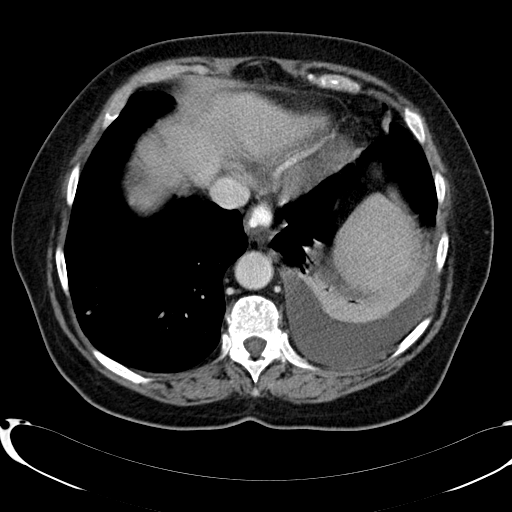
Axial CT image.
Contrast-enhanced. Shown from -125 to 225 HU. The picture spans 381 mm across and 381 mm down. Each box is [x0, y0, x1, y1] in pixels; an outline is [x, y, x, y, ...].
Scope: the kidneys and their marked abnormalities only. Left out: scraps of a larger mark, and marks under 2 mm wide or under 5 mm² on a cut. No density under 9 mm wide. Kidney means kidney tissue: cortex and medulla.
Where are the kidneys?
The slice lies above the level of the kidneys, by roughly 4 cm; no kidney tissue is cut.
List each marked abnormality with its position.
None.